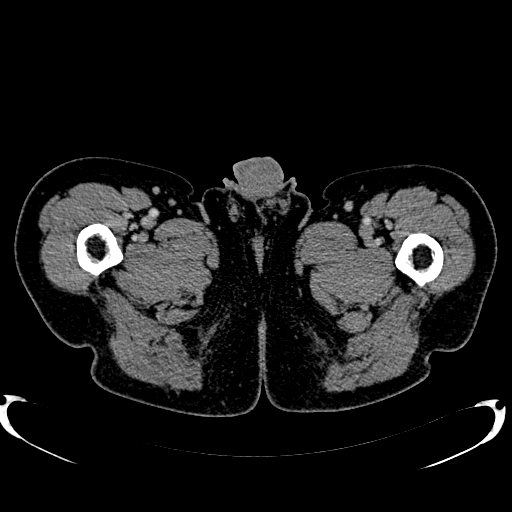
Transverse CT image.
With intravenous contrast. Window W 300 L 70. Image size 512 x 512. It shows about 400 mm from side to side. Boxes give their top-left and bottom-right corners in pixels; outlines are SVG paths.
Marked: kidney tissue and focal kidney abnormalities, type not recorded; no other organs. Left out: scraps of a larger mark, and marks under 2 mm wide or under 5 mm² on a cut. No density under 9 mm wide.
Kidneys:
No kidney is on this slice, which lies about 25 cm below the level of the kidneys.